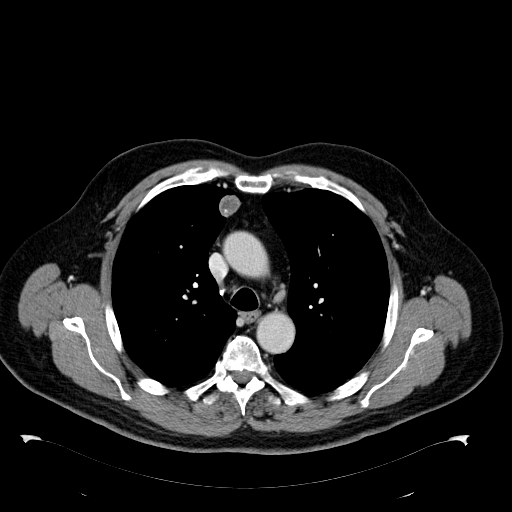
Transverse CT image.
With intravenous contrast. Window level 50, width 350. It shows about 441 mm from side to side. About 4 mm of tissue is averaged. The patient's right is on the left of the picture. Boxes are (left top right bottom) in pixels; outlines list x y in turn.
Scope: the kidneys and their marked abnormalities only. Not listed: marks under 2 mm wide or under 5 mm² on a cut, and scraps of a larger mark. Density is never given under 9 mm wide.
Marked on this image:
The slice lies above the level of the kidneys, by roughly 16 cm; no kidney tissue is cut.